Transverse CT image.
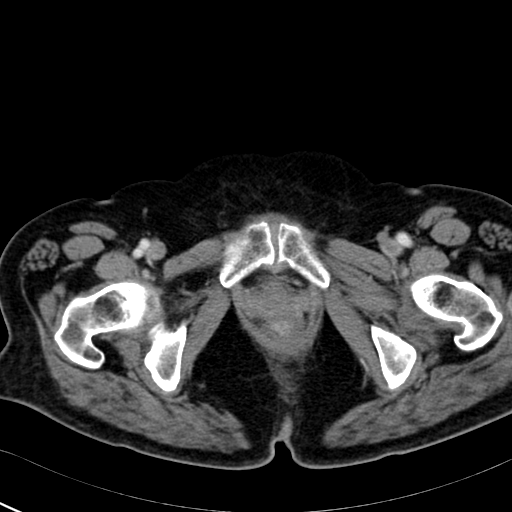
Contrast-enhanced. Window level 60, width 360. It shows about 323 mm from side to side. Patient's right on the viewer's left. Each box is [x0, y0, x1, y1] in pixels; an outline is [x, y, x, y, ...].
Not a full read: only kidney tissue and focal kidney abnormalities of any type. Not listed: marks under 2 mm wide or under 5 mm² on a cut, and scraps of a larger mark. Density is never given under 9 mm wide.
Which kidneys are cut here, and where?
This slice is roughly 18 cm below the level of the kidneys and shows no kidney.
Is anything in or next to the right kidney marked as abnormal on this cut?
No.
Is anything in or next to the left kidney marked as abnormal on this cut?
No.